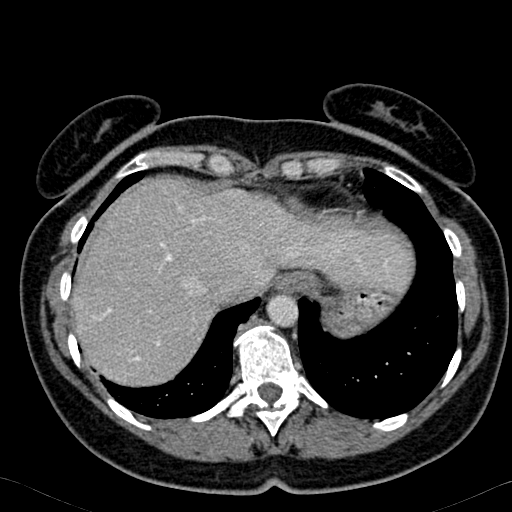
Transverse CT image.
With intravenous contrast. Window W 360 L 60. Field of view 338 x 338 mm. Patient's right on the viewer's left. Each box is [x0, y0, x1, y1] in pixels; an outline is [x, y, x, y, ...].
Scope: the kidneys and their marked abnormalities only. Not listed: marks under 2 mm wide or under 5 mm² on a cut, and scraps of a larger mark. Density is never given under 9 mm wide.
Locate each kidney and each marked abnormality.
The slice lies above the level of the kidneys, by less than 3 cm; no kidney tissue is cut.